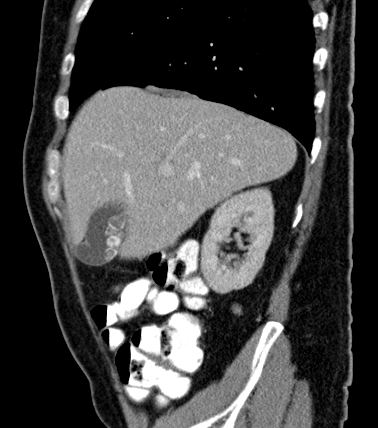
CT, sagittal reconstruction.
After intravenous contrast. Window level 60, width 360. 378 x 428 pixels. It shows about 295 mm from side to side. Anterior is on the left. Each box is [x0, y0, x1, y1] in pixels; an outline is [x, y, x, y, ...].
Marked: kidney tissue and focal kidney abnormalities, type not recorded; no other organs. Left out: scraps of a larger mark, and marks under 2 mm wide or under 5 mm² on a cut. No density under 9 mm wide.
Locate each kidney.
Right kidney [199, 187, 276, 296].
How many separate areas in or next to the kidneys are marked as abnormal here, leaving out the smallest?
None.
The right kidney shows no marked abnormality here.